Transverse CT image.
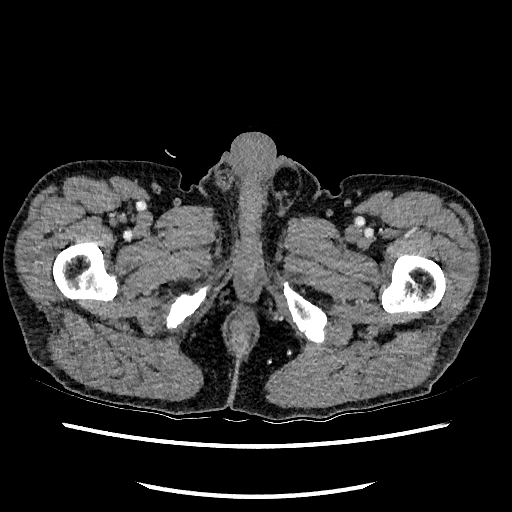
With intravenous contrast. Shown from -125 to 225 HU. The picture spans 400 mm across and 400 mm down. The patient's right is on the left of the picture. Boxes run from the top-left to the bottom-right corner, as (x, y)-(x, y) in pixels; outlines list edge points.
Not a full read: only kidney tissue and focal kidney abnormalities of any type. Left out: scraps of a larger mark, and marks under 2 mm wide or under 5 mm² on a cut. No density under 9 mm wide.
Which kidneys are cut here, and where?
This slice is roughly 25 cm below the level of the kidneys and shows no kidney.
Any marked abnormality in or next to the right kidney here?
No.
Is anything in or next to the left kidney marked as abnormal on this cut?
No.